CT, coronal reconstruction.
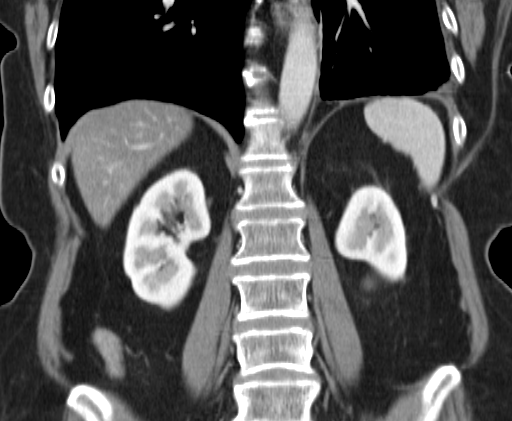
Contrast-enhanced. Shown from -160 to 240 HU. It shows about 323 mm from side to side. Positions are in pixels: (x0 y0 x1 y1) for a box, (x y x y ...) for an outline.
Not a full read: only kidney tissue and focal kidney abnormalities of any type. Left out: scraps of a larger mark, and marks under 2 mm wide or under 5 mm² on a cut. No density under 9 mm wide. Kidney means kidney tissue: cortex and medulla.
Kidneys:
The right renal parenchyma is at (121 168 212 309). Left kidney (334 184 408 282).
No abnormality is recorded in either kidney on this cut.